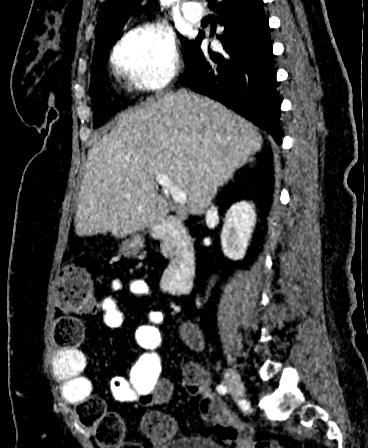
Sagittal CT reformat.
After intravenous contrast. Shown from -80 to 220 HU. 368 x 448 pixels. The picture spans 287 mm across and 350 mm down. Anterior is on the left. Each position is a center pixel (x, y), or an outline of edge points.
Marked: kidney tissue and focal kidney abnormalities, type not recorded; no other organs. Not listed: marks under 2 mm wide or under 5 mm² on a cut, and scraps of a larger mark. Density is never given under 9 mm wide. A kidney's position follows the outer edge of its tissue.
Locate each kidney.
Right kidney tissue: outline (239, 202) (248, 202) (253, 206) (254, 211) (256, 213) (256, 222) (250, 235) (247, 250) (244, 256) (240, 259) (231, 259) (227, 257) (224, 253) (224, 250) (221, 245) (221, 234) (223, 225) (226, 220) (227, 211) (230, 209) (231, 206).
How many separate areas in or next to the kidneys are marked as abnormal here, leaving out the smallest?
None.
The right kidney shows no marked lesion here.